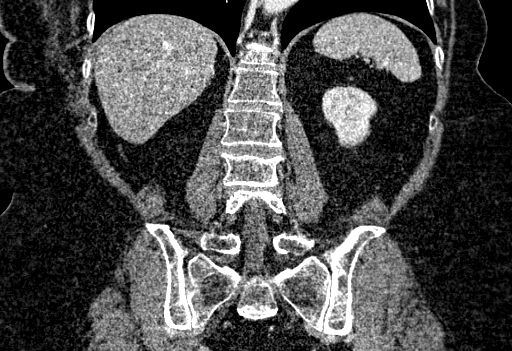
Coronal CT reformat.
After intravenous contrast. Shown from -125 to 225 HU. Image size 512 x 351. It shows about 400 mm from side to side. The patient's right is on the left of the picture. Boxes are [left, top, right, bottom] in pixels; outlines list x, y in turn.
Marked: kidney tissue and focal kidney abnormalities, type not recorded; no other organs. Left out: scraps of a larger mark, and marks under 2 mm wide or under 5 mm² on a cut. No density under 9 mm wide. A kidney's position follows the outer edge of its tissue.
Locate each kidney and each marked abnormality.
No right kidney on this image. Left kidney [321, 85, 378, 146].
| Finding | Site and notes | Size | Density | Location |
|---|---|---|---|---|
| focal lesion, left kidney | smaller than 5 mm in this plane | - | - | [347, 90, 353, 97] |